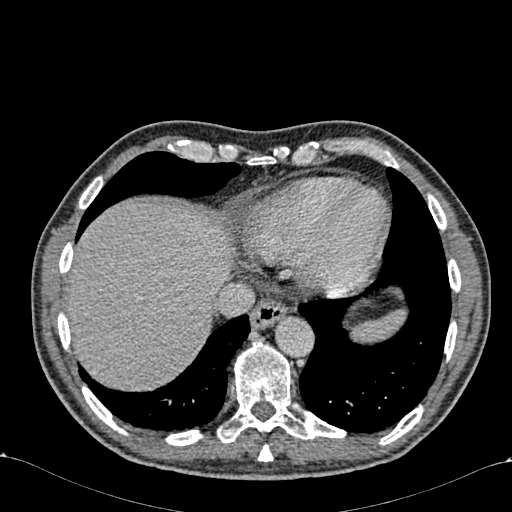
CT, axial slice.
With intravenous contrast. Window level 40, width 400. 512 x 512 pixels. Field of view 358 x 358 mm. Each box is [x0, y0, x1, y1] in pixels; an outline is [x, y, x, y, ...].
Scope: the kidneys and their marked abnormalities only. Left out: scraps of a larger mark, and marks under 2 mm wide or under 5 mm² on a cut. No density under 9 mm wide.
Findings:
No kidney is on this slice, which lies roughly 6 cm above the level of the kidney.